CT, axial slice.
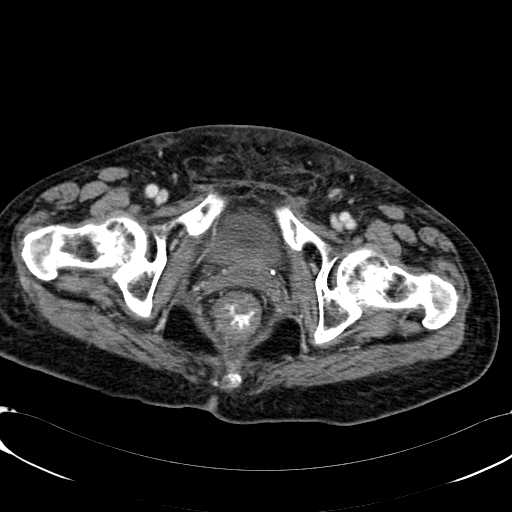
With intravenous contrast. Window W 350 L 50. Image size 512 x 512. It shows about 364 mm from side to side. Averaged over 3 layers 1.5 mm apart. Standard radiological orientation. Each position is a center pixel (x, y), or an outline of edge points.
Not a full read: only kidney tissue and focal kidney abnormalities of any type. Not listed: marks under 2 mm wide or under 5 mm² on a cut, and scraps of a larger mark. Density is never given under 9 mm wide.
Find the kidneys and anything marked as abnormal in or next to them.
No kidney is on this slice, which lies about 16 cm below the level of the kidneys.